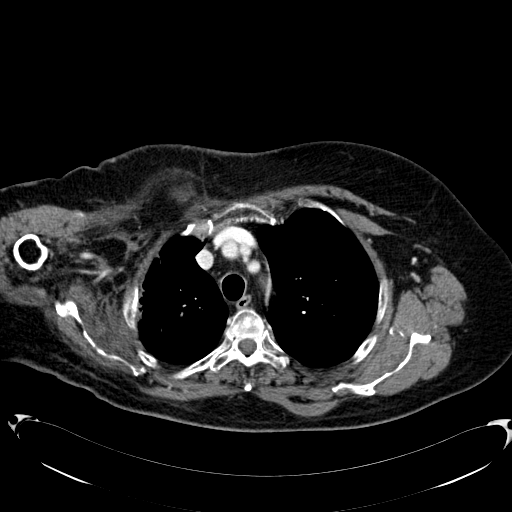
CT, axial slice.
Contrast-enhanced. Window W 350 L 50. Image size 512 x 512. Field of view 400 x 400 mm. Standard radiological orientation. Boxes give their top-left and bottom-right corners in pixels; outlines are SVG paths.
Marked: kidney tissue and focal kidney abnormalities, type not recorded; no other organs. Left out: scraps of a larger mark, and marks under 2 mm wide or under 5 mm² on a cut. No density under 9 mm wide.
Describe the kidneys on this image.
The slice lies above the level of the kidneys, by about 21 cm; no kidney tissue is cut.